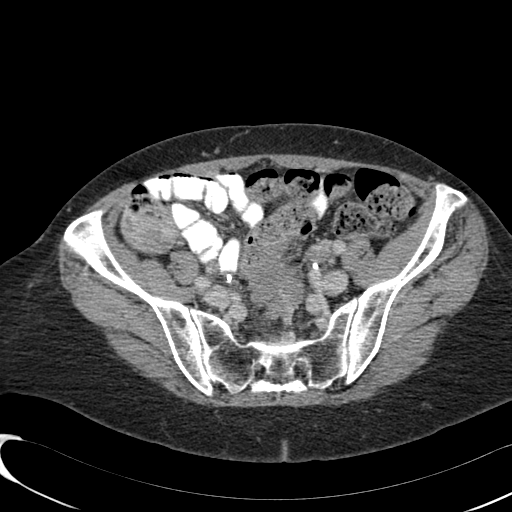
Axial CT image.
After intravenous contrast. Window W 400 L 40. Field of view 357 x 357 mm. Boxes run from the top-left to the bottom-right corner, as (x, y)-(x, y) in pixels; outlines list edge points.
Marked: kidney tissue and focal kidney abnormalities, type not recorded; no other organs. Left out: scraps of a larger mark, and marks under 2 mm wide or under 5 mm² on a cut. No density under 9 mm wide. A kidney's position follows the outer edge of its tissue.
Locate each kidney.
No kidney is on this slice, which lies roughly 9 cm below the level of the kidneys.
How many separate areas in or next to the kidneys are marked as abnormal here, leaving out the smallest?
None.